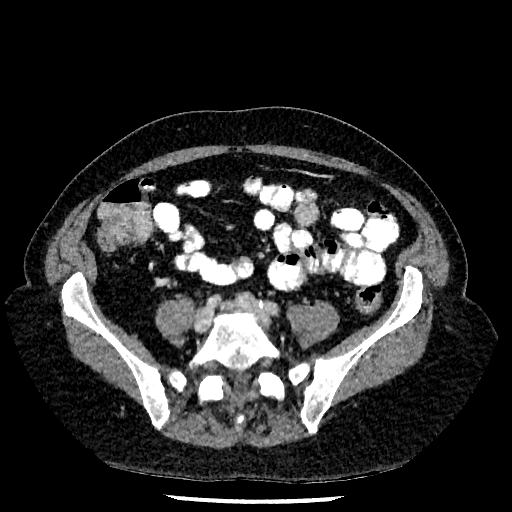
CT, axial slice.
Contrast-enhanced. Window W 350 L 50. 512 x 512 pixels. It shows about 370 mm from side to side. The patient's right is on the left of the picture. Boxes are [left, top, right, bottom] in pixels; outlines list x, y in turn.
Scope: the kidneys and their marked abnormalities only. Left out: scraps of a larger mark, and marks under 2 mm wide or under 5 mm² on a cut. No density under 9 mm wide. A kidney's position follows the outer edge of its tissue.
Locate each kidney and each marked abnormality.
No kidney is on this slice, which lies about 3 cm below the level of the kidneys.